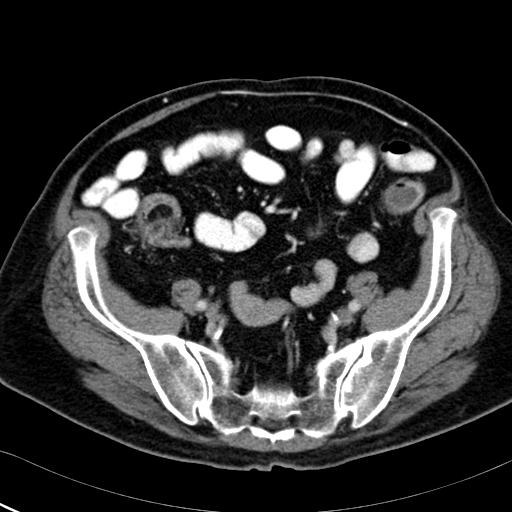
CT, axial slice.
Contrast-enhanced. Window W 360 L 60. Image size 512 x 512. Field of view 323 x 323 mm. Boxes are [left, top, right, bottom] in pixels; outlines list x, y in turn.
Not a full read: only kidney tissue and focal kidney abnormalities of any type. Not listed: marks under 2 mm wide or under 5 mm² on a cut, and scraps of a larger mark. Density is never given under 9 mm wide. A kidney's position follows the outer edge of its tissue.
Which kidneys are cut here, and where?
This slice is roughly 8 cm below the level of the kidneys and shows no kidney.
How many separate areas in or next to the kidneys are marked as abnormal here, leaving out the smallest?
None.